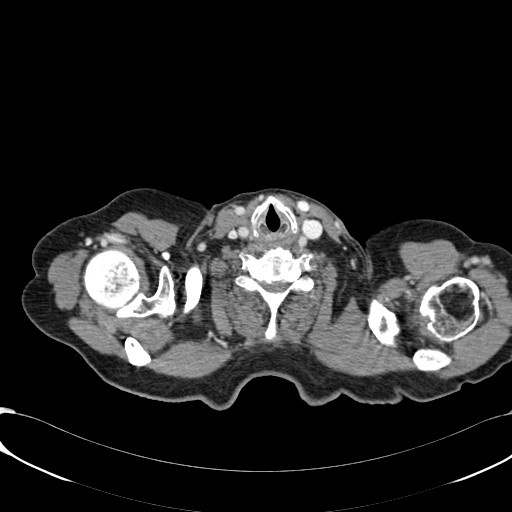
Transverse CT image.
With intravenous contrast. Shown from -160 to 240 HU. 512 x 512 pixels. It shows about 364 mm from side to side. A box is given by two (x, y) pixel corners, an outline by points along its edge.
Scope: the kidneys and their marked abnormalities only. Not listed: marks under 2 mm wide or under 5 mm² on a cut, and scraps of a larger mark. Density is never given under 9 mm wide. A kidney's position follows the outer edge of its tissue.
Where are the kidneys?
This slice is about 30 cm above the level of the kidneys and shows no kidney.
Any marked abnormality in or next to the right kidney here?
No.
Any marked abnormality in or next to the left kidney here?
No.